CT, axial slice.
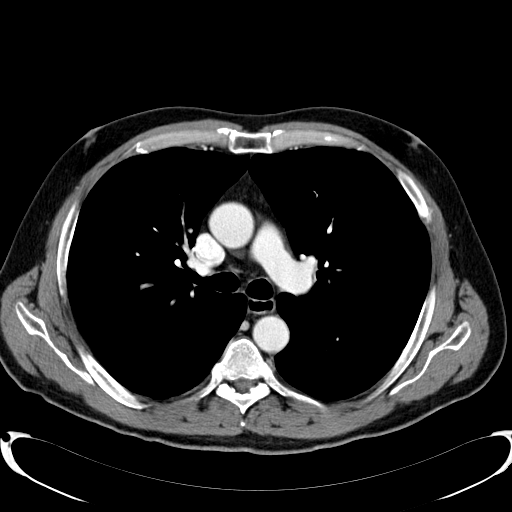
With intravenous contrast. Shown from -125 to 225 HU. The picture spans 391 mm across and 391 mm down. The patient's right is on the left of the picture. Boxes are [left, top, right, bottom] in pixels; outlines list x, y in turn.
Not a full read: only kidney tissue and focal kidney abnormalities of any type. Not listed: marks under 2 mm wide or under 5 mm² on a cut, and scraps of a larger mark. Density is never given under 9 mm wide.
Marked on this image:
This slice is about 19 cm above the level of the kidney and shows no kidney.